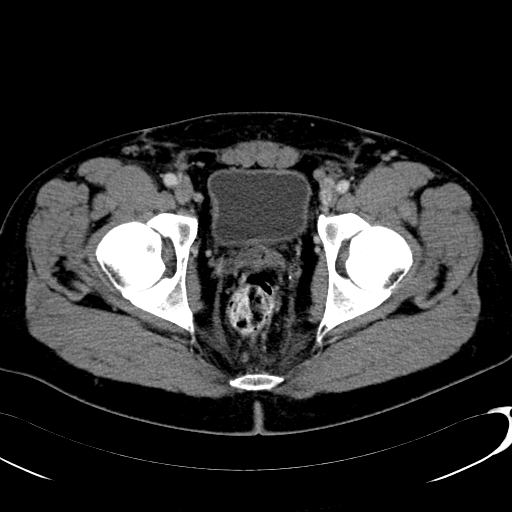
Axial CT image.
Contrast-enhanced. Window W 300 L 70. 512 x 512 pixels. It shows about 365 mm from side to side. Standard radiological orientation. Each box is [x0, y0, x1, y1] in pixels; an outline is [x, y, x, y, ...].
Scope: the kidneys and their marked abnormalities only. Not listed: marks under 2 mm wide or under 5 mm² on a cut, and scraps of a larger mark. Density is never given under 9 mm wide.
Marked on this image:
This slice is about 19 cm below the level of the kidneys and shows no kidney.